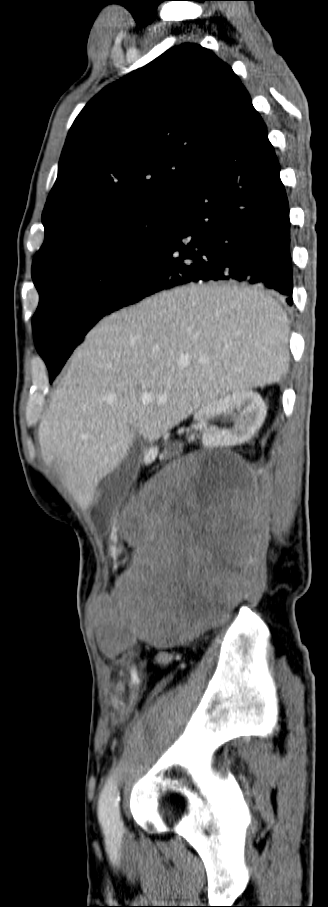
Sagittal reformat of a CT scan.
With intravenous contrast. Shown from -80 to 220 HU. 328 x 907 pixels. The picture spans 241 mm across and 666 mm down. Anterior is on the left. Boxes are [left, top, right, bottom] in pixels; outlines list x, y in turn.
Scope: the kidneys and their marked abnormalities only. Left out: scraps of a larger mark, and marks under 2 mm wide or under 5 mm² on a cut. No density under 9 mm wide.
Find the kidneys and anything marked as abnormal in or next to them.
Right kidney [197, 388, 269, 449].
No abnormality is recorded in the right kidney on this cut.